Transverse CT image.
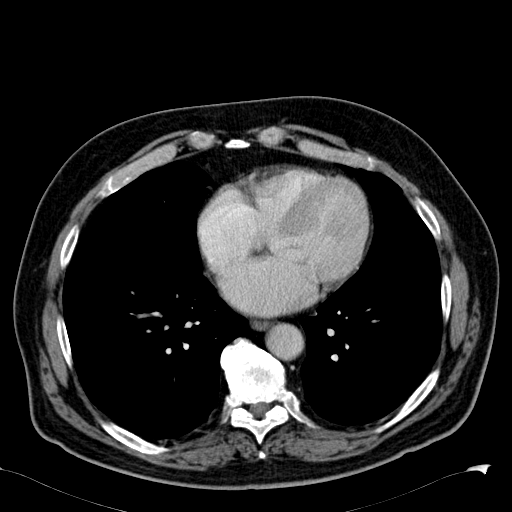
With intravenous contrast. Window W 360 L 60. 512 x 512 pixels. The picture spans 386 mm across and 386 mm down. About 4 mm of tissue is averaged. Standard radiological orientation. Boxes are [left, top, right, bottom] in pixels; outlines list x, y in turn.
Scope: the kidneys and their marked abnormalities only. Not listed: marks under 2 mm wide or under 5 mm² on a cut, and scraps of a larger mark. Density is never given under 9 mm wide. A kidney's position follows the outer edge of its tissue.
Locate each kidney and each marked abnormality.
The slice lies above the level of the kidney, by about 12 cm; no kidney tissue is cut.